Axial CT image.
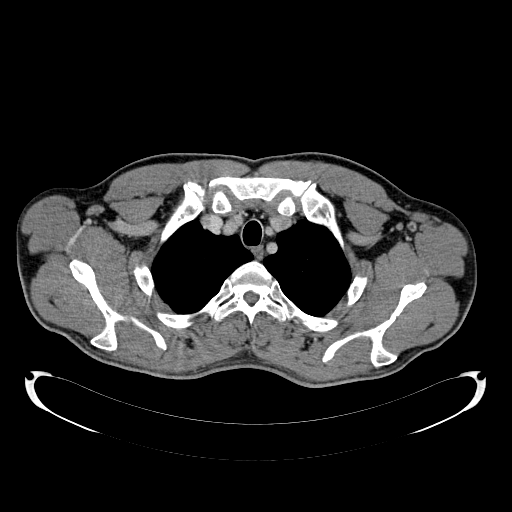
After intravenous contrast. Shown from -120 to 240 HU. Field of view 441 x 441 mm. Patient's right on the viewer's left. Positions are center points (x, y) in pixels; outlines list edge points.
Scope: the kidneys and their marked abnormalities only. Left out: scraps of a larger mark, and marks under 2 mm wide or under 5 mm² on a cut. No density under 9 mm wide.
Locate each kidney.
The slice lies above the level of the kidneys, by roughly 26 cm; no kidney tissue is cut.
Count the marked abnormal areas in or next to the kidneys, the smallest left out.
None.